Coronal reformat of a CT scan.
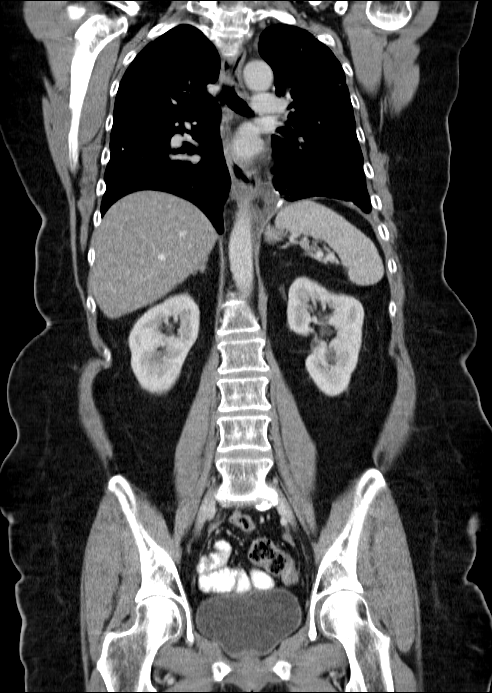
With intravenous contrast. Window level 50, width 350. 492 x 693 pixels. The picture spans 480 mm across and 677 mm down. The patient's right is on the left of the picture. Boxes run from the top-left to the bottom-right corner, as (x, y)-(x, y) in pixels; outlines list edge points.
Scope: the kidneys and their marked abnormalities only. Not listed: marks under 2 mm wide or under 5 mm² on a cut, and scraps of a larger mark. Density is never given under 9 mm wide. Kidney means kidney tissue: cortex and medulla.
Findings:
The right renal parenchyma is at (127, 294)-(202, 393). Left kidney tissue: (286, 276)-(366, 396).
No focal abnormality is marked in either kidney on this image.